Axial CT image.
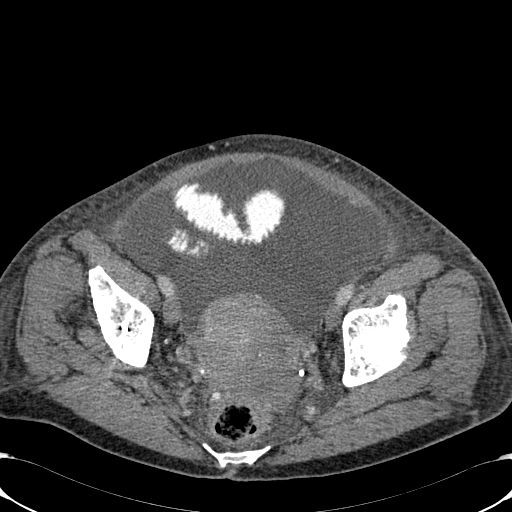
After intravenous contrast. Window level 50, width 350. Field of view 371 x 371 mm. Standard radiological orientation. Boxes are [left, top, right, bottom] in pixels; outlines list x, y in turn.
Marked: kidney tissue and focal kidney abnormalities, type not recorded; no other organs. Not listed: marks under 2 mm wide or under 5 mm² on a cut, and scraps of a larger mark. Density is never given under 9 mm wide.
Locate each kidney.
The slice lies below the level of the kidneys, by roughly 12 cm; no kidney tissue is cut.
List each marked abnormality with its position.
None.